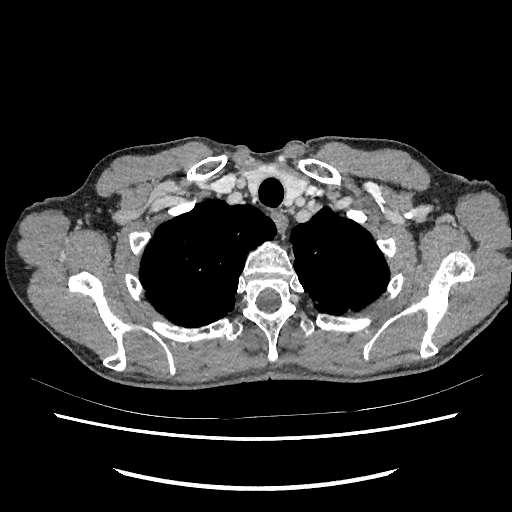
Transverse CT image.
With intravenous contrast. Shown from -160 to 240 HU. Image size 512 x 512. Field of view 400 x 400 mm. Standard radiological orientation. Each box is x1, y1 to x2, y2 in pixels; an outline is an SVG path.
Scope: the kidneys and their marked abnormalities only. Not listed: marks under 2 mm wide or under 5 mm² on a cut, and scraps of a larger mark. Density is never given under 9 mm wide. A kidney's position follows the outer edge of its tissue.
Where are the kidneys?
The slice lies above the level of the kidneys, by about 25 cm; no kidney tissue is cut.
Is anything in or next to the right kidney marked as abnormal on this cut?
No.
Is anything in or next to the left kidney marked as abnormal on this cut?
No.